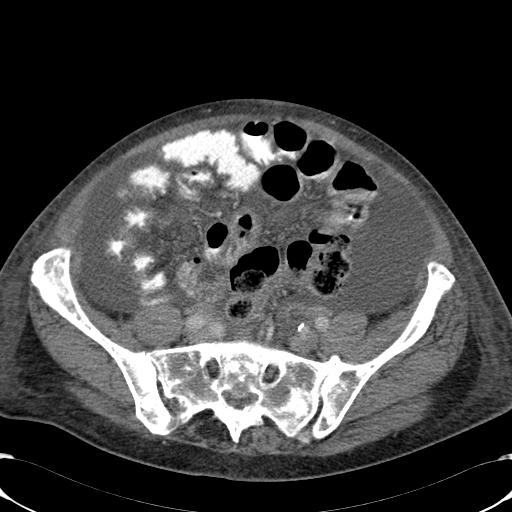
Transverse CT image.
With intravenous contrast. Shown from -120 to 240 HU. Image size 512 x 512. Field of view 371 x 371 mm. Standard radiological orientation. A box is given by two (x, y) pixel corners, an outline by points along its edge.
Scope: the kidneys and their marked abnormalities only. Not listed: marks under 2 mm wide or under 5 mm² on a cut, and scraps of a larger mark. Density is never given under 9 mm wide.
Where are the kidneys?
This slice is about 6 cm below the level of the kidneys and shows no kidney.
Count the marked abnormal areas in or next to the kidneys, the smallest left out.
None.